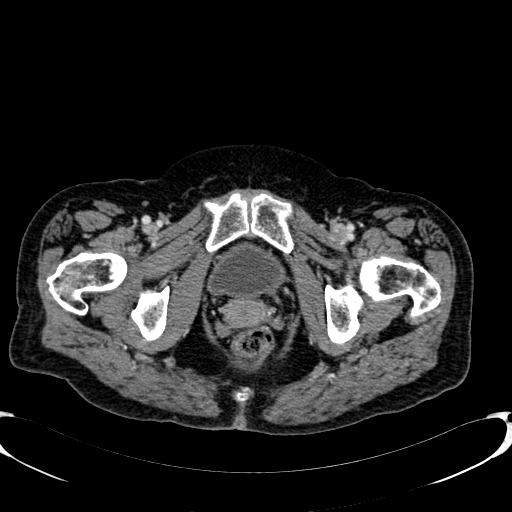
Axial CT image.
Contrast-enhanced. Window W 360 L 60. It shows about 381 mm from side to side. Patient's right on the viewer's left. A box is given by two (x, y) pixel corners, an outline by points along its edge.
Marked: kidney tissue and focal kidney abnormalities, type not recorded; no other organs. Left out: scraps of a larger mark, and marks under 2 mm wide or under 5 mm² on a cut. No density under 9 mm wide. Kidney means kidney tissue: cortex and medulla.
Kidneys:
No kidney is on this slice, which lies about 15 cm below the level of the kidney.